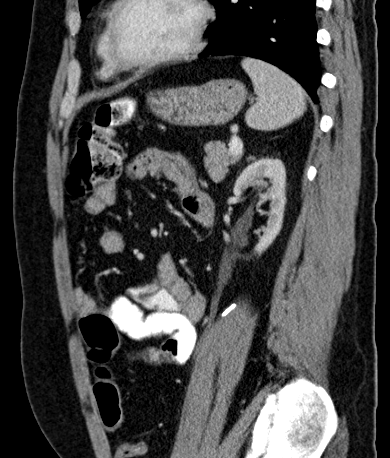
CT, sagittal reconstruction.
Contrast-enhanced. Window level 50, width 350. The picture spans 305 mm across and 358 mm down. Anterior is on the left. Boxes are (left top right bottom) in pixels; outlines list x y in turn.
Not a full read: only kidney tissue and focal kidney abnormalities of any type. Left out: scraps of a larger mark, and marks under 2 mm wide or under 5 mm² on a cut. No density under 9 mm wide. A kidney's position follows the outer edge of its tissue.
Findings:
The left renal parenchyma is at (231 156 288 254).
The left kidney shows no marked focal abnormality here.